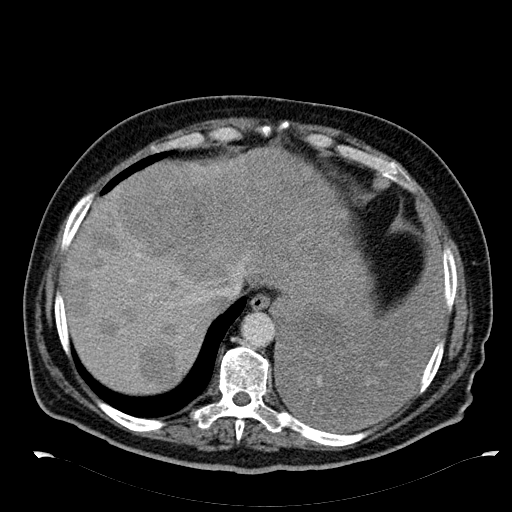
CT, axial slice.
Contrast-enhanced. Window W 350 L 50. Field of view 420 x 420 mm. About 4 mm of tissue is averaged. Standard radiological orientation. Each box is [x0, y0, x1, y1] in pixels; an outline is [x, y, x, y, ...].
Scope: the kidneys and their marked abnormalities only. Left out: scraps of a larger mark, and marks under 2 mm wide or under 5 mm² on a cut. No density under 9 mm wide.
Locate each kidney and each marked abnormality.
The slice lies above the level of the kidneys, by about 7 cm; no kidney tissue is cut.